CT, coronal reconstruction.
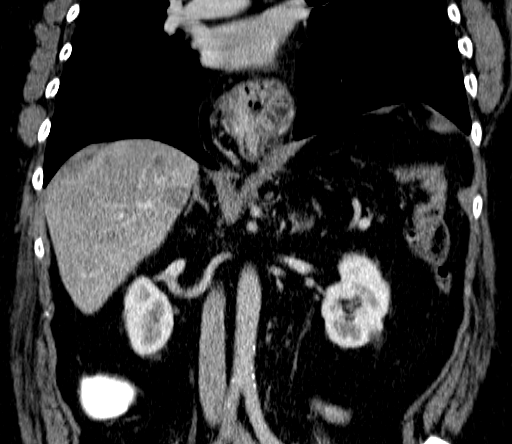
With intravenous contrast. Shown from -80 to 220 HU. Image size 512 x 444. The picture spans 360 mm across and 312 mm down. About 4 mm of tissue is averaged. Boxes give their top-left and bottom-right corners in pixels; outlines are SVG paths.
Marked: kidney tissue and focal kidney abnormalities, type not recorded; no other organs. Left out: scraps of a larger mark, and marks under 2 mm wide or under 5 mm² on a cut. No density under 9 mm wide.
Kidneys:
Right kidney tissue: x1=123 y1=275 x2=175 y2=360. Left kidney tissue: outline M350 254L363 255L375 263L380 271L382 278L388 285L390 290V302L387 313L383 319V330L374 331L369 337L370 341L365 346L361 348L344 349L339 347L327 335L326 324L322 313V305L327 289L338 283L341 279V276L338 270L340 262L344 257Z.
Left renal lesion, at x1=368 y1=330 x2=383 y2=348; only its edge is cut here.
No focal abnormality is marked in the right kidney on this image.